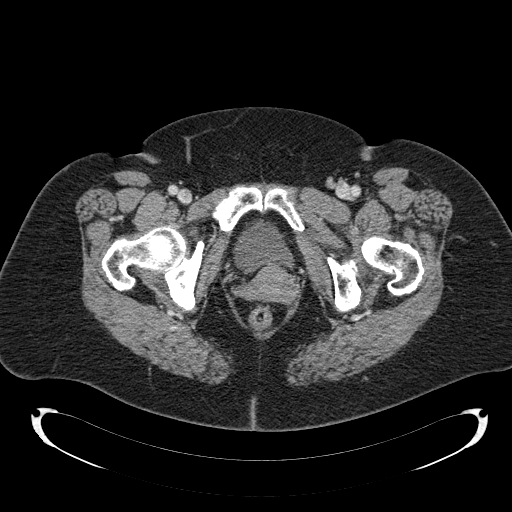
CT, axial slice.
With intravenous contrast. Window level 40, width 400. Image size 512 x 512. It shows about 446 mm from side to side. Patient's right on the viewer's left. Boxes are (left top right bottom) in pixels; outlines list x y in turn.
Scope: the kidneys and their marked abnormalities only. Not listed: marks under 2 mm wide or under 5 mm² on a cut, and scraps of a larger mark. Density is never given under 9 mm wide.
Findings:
This slice is roughly 17 cm below the level of the kidneys and shows no kidney.